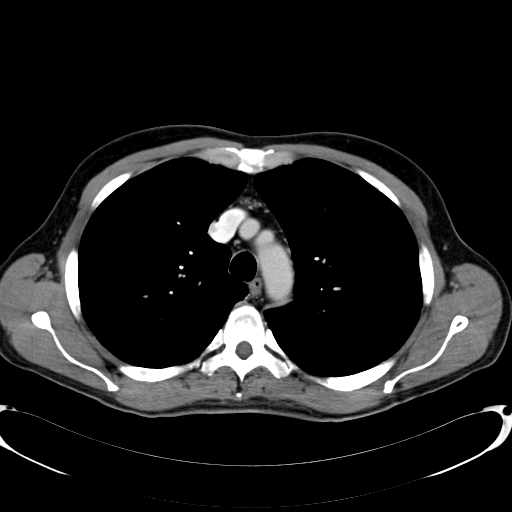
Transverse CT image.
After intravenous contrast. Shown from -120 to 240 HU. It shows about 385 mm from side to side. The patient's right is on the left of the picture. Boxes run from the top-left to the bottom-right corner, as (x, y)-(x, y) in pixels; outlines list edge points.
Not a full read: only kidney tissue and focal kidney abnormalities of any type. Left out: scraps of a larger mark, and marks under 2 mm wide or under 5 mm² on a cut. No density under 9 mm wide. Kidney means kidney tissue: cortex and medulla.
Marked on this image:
The slice lies above the level of the kidneys, by about 23 cm; no kidney tissue is cut.